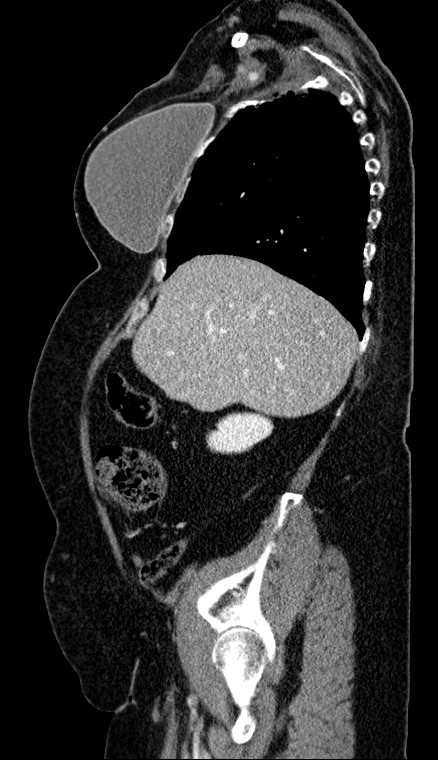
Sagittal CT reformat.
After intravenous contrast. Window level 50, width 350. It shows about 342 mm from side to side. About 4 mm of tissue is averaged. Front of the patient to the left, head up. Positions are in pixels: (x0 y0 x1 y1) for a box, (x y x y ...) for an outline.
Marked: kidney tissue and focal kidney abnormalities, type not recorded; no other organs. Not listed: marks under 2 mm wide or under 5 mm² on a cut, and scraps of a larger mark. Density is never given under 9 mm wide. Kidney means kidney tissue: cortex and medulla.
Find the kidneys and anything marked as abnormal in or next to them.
Right kidney tissue: outline (235 414 249 414 262 417 270 422 272 430 268 436 254 445 241 451 220 452 213 450 209 446 210 436 217 429 223 420).
No focal abnormality is recorded in the right kidney on this cut.